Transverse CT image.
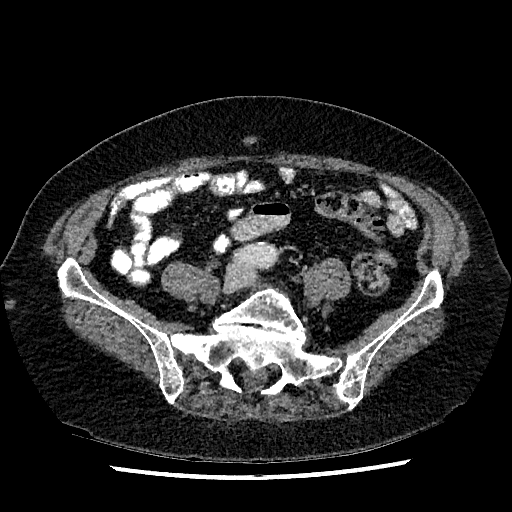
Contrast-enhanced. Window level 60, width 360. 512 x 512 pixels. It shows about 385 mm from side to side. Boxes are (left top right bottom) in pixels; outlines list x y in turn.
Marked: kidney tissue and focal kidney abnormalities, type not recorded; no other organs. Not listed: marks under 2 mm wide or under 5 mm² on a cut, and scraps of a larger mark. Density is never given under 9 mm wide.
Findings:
The slice lies below the level of the kidneys, by about 6 cm; no kidney tissue is cut.